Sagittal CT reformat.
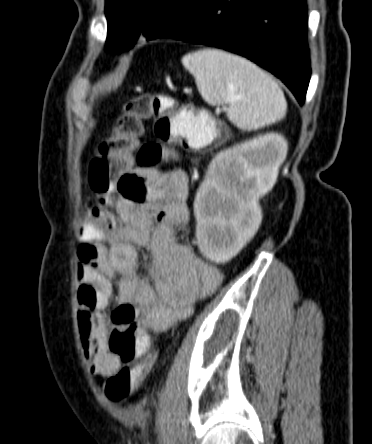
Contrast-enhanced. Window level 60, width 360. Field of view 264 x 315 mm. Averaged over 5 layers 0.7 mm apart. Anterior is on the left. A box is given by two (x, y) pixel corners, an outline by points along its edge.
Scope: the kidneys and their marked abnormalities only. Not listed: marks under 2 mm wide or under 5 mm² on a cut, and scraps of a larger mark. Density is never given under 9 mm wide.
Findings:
Left kidney tissue: outline (266, 133) (279, 133) (282, 135) (288, 143) (288, 152) (282, 164) (277, 181) (273, 189) (260, 201) (260, 205) (262, 209) (262, 222) (260, 227) (255, 236) (234, 259) (227, 263) (214, 263) (204, 257) (195, 241) (195, 196) (201, 185) (207, 169) (221, 151) (229, 149) (243, 141) (250, 140) (258, 135) (263, 135).
No focal abnormality is marked in the left kidney on this image.